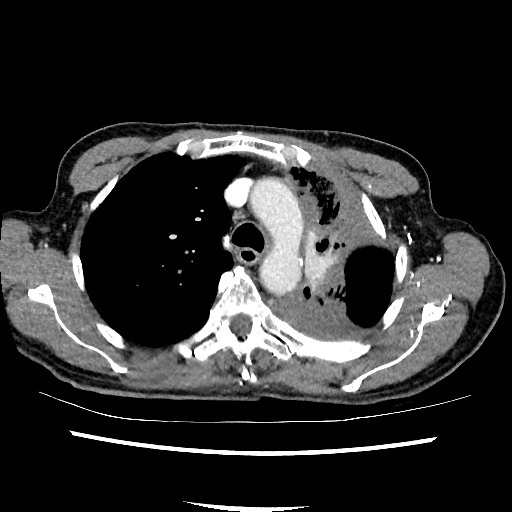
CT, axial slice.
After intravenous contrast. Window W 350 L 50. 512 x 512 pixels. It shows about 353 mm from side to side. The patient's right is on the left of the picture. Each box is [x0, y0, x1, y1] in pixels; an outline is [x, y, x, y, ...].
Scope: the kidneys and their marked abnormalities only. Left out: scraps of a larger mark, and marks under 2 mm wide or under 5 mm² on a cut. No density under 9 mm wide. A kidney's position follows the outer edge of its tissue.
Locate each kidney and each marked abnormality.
This slice is about 18 cm above the level of the kidneys and shows no kidney.